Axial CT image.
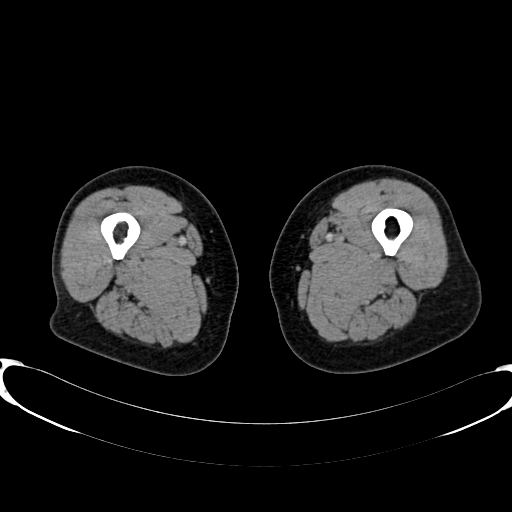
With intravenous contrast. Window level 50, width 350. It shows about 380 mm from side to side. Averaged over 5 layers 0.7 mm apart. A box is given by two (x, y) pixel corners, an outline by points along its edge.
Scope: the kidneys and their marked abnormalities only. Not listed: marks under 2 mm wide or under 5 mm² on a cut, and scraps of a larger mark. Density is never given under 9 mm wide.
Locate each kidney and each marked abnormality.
The slice lies below the level of the kidneys, by roughly 33 cm; no kidney tissue is cut.